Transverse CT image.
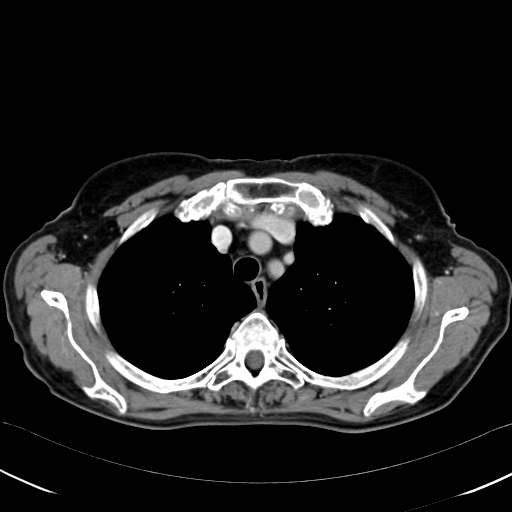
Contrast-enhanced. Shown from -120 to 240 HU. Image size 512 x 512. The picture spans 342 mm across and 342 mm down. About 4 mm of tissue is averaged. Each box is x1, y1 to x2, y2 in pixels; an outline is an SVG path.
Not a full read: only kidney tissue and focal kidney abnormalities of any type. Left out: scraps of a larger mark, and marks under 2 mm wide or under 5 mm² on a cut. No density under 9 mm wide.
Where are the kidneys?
This slice is about 22 cm above the level of the kidneys and shows no kidney.
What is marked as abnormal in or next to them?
None.